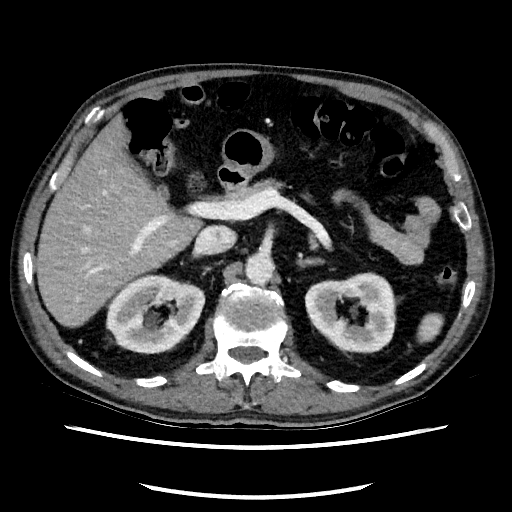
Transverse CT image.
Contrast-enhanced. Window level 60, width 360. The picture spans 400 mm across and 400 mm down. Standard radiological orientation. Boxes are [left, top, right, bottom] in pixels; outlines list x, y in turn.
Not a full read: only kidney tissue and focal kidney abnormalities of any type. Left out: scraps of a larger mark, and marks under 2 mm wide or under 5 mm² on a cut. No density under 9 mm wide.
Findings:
Right kidney tissue: [106, 274, 207, 356]. The left renal parenchyma is at [303, 272, 398, 355].
| Finding | Site and notes | Size | Density | Location |
|---|---|---|---|---|
| focal abnormality, left kidney | seen only at its margin on this cut | - | - | [390, 313, 396, 319] |
No focal abnormality is marked in the right kidney on this image.